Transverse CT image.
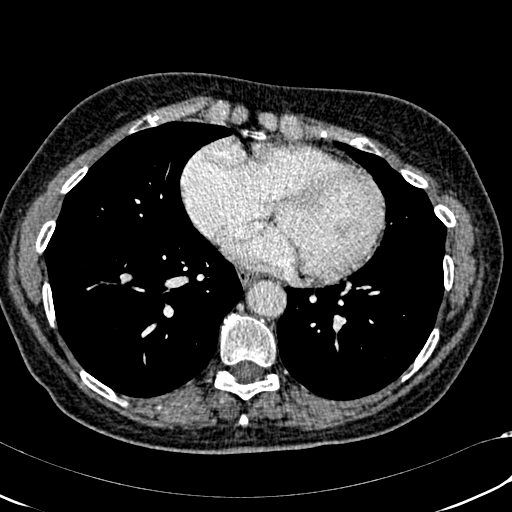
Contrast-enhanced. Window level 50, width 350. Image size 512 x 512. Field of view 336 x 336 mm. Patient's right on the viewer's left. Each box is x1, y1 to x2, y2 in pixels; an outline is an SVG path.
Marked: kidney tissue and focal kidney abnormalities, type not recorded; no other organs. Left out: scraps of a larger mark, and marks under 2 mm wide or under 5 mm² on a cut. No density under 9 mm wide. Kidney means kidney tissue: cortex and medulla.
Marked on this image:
No kidney is on this slice, which lies roughly 9 cm above the level of the kidneys.